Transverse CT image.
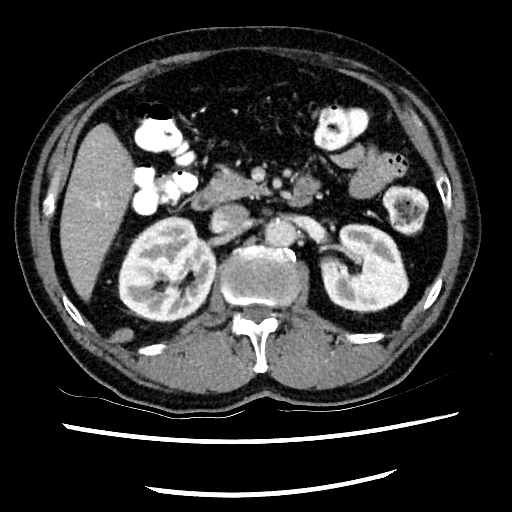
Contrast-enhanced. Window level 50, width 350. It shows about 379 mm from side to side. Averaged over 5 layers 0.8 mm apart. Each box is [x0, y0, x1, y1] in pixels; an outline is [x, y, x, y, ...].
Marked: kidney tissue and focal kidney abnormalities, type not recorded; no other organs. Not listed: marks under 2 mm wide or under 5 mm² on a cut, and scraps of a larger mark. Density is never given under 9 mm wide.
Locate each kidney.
The right renal parenchyma is at [117, 215, 218, 322]. Left kidney [320, 222, 410, 314], at the level of its middle third.
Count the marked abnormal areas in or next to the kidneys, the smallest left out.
None.
No focal abnormality is marked in either kidney on this image.